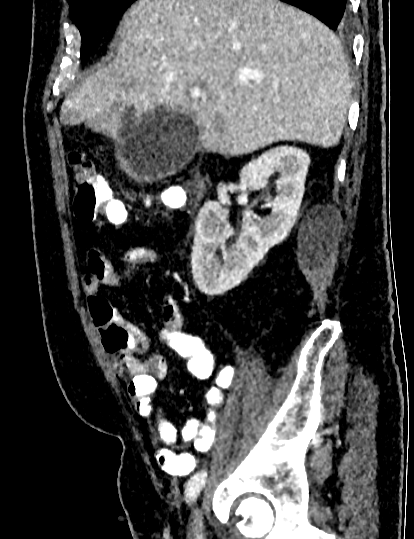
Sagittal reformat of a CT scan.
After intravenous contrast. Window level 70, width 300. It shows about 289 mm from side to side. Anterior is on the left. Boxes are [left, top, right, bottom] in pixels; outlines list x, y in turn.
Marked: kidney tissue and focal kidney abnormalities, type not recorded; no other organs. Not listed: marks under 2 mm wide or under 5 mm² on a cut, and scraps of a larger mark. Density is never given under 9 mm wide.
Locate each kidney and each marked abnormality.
The right renal parenchyma is at [190, 144, 312, 298].
The right kidney shows no marked focal abnormality here.